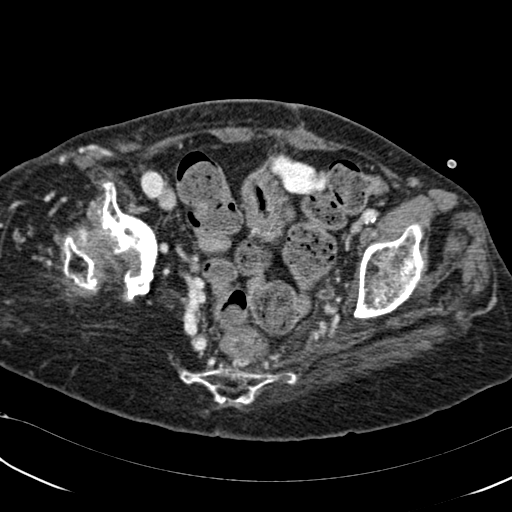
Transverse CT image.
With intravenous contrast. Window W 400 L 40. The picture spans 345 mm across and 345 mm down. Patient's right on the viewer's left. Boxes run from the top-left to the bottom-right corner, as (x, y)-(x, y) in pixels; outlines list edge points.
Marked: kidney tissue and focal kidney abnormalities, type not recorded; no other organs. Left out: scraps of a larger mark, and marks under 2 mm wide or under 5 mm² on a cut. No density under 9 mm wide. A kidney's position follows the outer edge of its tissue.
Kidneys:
No kidney is on this slice, which lies roughly 15 cm below the level of the kidney.